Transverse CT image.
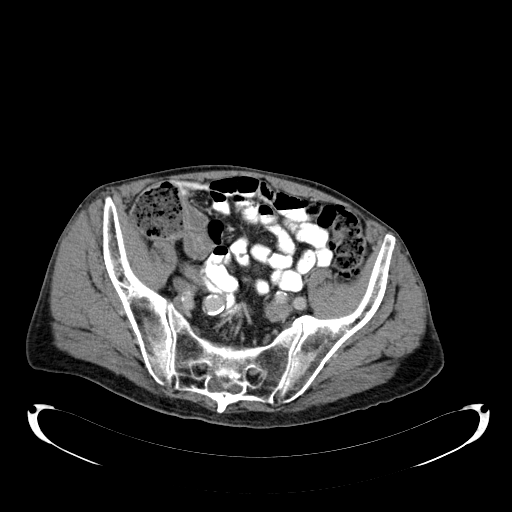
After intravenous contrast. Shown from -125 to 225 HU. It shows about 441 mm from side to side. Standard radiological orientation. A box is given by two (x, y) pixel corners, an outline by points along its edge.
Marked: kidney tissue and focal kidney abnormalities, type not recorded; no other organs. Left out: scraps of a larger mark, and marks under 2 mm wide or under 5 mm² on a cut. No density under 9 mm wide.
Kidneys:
No kidney is on this slice, which lies about 5 cm below the level of the kidneys.